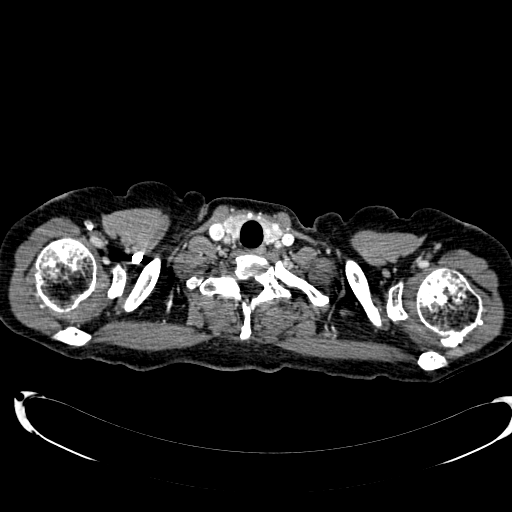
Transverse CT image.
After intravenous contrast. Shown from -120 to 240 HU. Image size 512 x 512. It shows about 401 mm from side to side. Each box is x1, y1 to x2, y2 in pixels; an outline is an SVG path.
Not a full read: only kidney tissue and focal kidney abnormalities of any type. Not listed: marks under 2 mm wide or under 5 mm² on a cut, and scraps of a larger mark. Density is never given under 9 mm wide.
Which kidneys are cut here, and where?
No kidney is on this slice, which lies about 29 cm above the level of the kidneys.
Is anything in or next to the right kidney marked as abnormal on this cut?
No.
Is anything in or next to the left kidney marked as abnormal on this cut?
No.